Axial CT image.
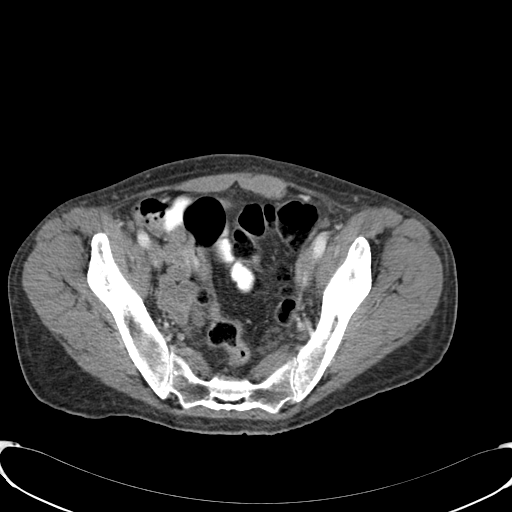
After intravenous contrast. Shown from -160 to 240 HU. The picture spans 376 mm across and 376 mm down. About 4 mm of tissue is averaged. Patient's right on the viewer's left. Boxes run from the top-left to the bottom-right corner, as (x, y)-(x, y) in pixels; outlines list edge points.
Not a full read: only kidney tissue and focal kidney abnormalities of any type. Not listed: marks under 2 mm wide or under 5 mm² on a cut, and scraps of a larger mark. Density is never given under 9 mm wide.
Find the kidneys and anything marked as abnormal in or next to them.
No kidney is on this slice, which lies roughly 12 cm below the level of the kidneys.